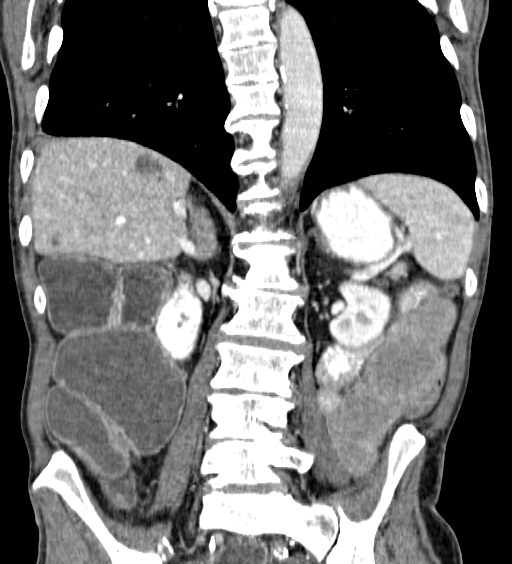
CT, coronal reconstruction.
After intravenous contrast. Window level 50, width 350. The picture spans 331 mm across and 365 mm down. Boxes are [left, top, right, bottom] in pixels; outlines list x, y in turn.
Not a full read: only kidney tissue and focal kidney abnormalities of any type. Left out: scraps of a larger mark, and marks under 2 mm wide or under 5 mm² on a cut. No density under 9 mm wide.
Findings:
No right kidney on this image. The left renal parenchyma is at [328, 281, 390, 348].
The left kidney shows no marked lesion here.